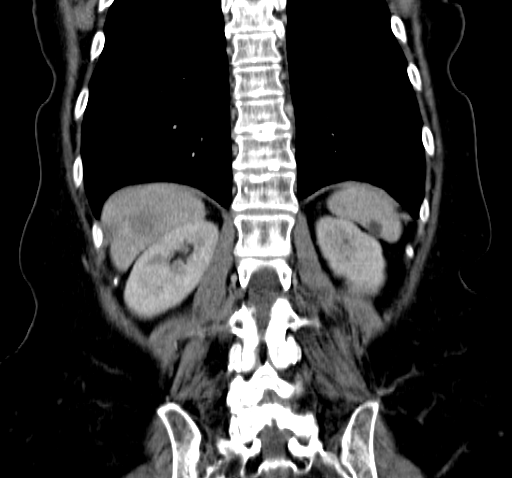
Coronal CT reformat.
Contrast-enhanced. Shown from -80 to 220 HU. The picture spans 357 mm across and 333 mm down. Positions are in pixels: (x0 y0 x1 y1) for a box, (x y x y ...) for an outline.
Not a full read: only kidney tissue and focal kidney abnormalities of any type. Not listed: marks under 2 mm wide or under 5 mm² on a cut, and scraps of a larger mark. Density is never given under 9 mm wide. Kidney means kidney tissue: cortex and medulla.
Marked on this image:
Right kidney (123 220 220 319). Left kidney (314 214 386 297).
No focal abnormality is marked in either kidney on this image.